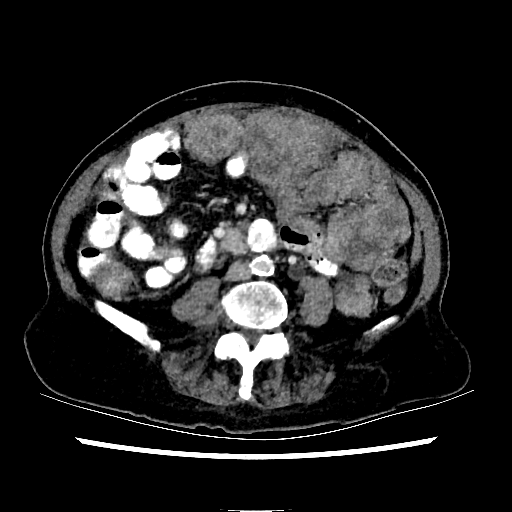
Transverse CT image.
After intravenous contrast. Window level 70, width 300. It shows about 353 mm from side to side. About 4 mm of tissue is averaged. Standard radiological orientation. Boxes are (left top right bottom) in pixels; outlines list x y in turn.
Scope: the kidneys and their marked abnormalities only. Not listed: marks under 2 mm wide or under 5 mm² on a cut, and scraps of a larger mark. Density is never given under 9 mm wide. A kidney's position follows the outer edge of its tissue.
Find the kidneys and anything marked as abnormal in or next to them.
This slice is less than 3 cm below the level of the kidneys and shows no kidney.